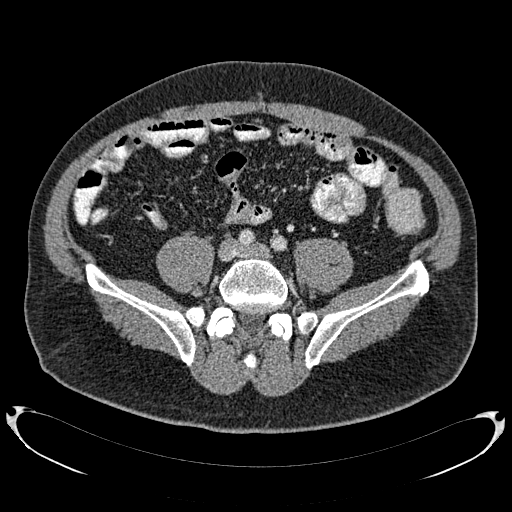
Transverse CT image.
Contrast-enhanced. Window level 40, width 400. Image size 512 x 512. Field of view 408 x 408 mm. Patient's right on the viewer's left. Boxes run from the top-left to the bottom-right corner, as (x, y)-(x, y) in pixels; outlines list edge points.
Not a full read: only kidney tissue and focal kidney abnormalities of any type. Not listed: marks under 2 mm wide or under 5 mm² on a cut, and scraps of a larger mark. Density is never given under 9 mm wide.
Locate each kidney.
This slice is less than 3 cm below the level of the kidneys and shows no kidney.
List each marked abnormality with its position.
None.